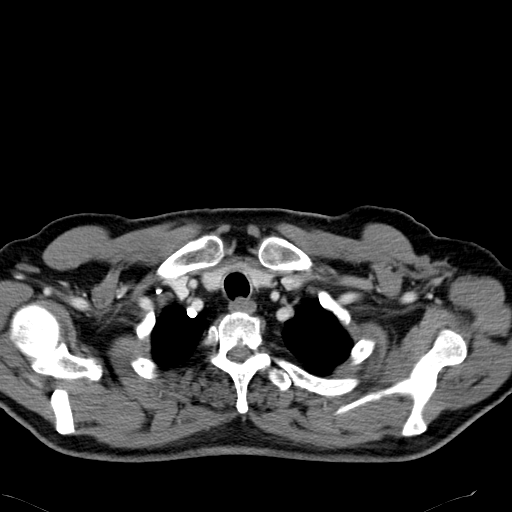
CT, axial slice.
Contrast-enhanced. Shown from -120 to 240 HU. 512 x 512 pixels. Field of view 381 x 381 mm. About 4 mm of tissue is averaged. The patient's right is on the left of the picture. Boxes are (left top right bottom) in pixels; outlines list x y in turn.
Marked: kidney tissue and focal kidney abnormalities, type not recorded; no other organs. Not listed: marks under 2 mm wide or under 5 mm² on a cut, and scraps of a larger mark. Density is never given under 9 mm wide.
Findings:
This slice is about 24 cm above the level of the kidneys and shows no kidney.